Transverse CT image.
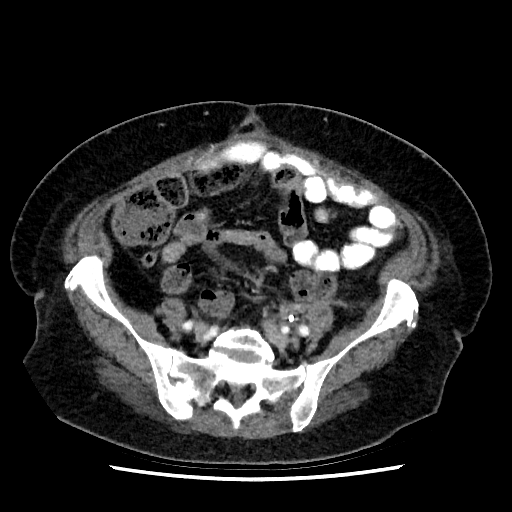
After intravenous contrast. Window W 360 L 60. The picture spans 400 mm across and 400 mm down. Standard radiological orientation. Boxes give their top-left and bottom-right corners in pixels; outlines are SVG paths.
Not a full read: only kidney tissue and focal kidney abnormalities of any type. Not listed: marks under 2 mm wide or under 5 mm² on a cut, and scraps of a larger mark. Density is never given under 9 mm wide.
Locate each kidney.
The slice lies below the level of the kidneys, by about 6 cm; no kidney tissue is cut.
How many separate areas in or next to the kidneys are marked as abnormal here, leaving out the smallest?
None.